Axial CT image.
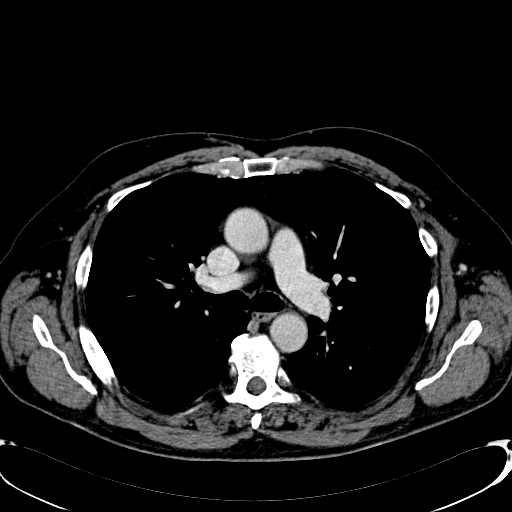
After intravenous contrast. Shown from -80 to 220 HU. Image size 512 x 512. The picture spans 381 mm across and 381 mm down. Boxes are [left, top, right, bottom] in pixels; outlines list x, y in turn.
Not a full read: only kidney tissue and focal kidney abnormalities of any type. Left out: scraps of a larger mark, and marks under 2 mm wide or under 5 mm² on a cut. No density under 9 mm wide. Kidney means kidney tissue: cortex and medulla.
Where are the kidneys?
No kidney is on this slice, which lies roughly 19 cm above the level of the kidneys.
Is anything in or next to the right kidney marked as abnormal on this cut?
No.
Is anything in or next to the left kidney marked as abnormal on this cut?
No.